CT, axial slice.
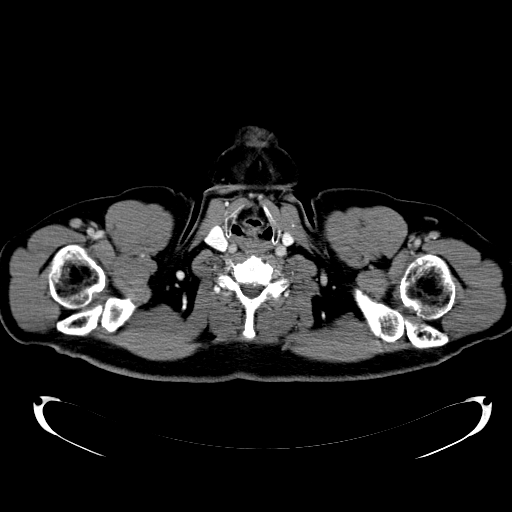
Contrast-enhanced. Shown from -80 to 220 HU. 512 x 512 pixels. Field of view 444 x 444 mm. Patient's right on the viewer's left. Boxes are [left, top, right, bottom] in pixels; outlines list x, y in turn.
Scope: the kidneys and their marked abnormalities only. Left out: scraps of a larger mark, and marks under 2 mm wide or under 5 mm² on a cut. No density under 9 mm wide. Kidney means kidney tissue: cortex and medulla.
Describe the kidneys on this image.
No kidney is on this slice, which lies roughly 32 cm above the level of the kidneys.